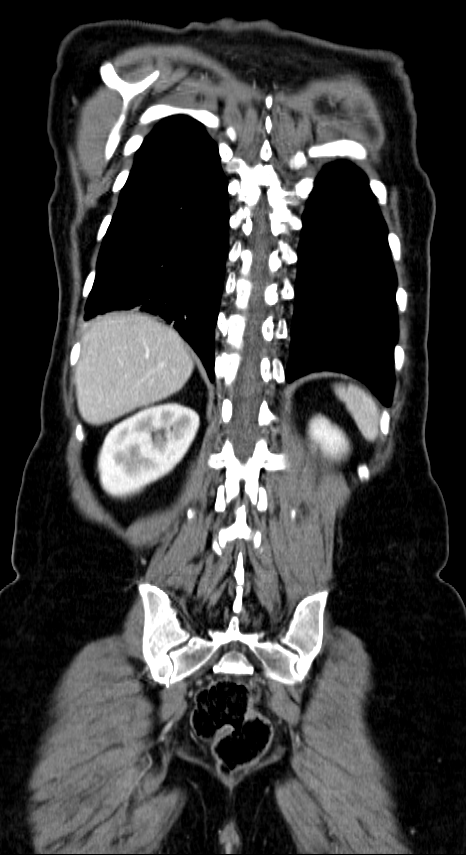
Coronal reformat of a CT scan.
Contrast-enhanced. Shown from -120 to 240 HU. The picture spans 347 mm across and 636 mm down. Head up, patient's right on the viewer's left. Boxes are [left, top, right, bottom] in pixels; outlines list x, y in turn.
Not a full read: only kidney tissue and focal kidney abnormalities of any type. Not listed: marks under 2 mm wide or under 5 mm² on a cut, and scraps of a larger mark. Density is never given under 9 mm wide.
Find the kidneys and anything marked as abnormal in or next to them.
Right kidney tissue: outline [162, 403, 181, 403, 186, 407, 194, 409, 198, 414, 200, 419, 199, 428, 188, 451, 170, 473, 159, 478, 157, 481, 152, 482, 142, 490, 134, 494, 125, 496, 123, 498, 107, 493, 100, 483, 98, 468, 99, 454, 107, 435, 116, 425, 127, 417, 132, 416, 142, 409, 146, 409]. Left kidney tissue: outline [319, 415, 327, 418, 335, 426, 342, 430, 348, 439, 349, 453, 346, 455, 346, 457, 339, 461, 329, 461, 322, 457, 322, 455, 316, 449, 313, 449, 311, 447, 309, 439, 309, 424, 313, 418].
No focal abnormality is recorded in either kidney on this cut.